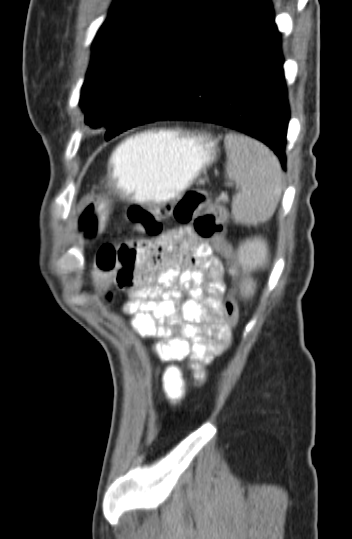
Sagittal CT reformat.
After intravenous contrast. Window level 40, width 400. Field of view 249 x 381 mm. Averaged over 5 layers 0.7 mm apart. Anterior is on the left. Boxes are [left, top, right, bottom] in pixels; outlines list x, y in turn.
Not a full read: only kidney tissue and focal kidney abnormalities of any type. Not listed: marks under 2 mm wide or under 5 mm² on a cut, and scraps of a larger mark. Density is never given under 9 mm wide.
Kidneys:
Left kidney tissue: in two parts, outline [252, 237, 260, 237, 265, 242, 268, 248, 268, 255, 264, 265, 260, 266, 256, 270, 253, 270, 251, 272, 244, 272, 240, 267, 237, 250, 240, 244] and outline [247, 278, 251, 279, 255, 285, 253, 294, 251, 297, 245, 297, 240, 294, 240, 285].
The left kidney shows no marked focal abnormality here.